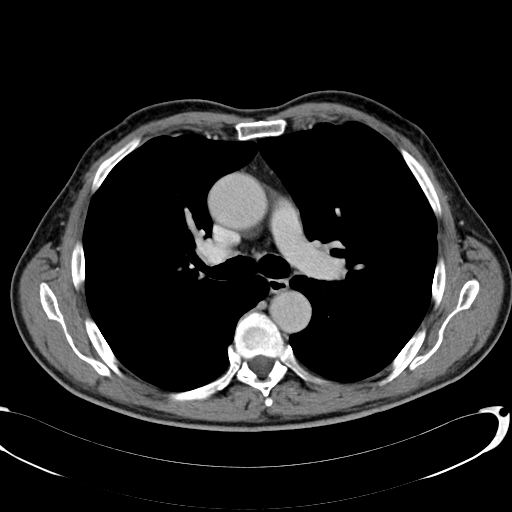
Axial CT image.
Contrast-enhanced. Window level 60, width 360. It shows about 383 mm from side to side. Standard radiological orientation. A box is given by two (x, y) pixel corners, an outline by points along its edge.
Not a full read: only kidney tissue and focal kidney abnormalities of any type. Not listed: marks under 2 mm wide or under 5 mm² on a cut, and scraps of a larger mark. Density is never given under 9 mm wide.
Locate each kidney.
The slice lies above the level of the kidneys, by about 18 cm; no kidney tissue is cut.
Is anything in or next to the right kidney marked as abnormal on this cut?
No.
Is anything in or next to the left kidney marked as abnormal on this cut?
No.